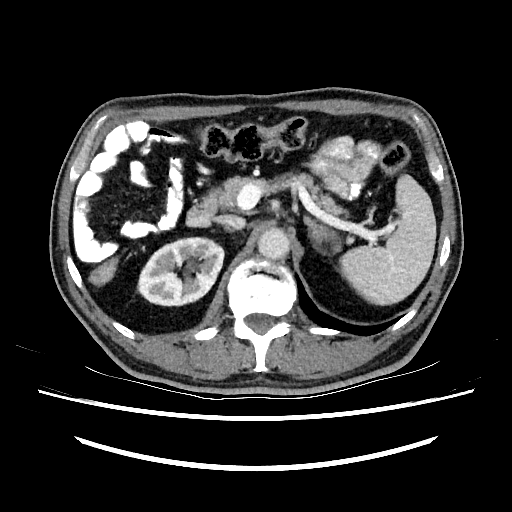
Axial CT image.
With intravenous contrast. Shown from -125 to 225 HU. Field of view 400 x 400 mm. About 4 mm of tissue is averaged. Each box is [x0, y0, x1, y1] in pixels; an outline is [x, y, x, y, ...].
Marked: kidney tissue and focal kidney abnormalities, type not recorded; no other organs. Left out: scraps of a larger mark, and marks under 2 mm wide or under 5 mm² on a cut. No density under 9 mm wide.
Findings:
The right renal parenchyma is at [137, 235, 227, 309]. The left kidney is not seen on this cut.
The right kidney shows no marked abnormality here.